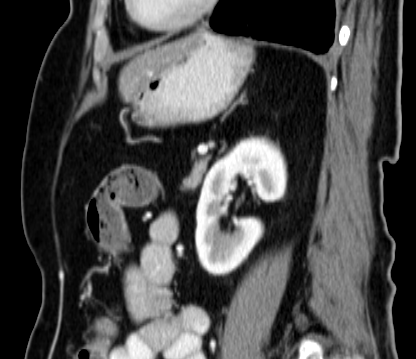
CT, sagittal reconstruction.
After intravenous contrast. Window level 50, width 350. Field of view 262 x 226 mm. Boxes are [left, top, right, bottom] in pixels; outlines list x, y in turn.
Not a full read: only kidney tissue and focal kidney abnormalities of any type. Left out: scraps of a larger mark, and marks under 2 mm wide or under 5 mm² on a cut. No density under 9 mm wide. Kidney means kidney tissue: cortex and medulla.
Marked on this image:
Left kidney [193, 138, 287, 277].
No focal abnormality is marked in the left kidney on this image.